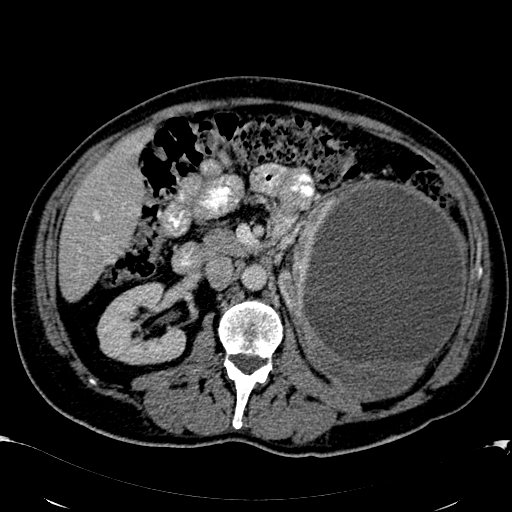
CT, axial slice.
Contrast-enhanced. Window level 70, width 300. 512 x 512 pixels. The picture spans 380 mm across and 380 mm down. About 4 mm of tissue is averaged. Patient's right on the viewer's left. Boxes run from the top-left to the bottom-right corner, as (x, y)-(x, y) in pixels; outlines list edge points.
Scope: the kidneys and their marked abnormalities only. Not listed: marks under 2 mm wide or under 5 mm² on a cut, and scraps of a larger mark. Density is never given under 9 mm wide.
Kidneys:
Right kidney tissue: (95, 281)-(187, 364), cut through its mid portion. Left kidney tissue: outline (351, 184) (359, 185) (350, 189) (339, 197) (330, 206) (323, 216) (312, 240) (302, 282) (302, 310) (304, 317) (311, 326) (321, 344) (331, 353) (352, 364) (368, 367) (386, 368) (415, 363) (429, 358) (426, 366) (416, 380) (404, 392) (385, 400) (358, 400) (352, 398) (334, 386) (312, 365) (306, 355) (302, 341) (292, 321) (292, 317) (287, 302) (284, 300) (284, 297) (280, 290) (280, 274) (282, 270) (284, 270) (284, 267) (287, 272) (288, 272) (290, 249) (307, 216) (317, 202) (324, 196) (341, 186).
[{"finding": "focal lesion", "kidney": "left", "size": "139 mm", "density": "about 15 HU inside, near water density", "location": "outline (369, 182) (389, 182) (408, 185) (418, 191) (433, 202) (448, 217) (458, 233) (462, 245) (465, 260) (465, 279) (467, 284) (462, 312) (458, 318) (449, 340) (443, 343) (430, 357) (420, 362) (387, 368) (367, 367) (351, 364) (330, 353) (321, 345) (303, 315) (302, 281) (311, 242) (317, 227) (326, 210) (338, 197) (351, 188)"}]
No focal lesion is recorded in the right kidney on this cut.